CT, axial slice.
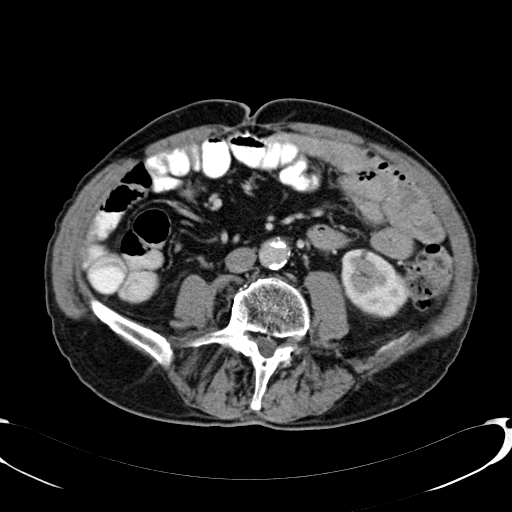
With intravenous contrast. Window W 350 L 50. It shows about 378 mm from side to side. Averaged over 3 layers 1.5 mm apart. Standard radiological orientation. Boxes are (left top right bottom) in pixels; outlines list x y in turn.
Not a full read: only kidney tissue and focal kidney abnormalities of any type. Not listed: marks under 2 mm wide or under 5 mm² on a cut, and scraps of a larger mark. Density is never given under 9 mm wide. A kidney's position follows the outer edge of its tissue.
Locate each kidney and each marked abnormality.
This cut lies at the very end of the right kidney. The left renal parenchyma is at (339 247 411 319); the slice crosses its lower pole.
- 9 by 5 mm abnormality of the left kidney, anterior part, at (359 248 370 261).